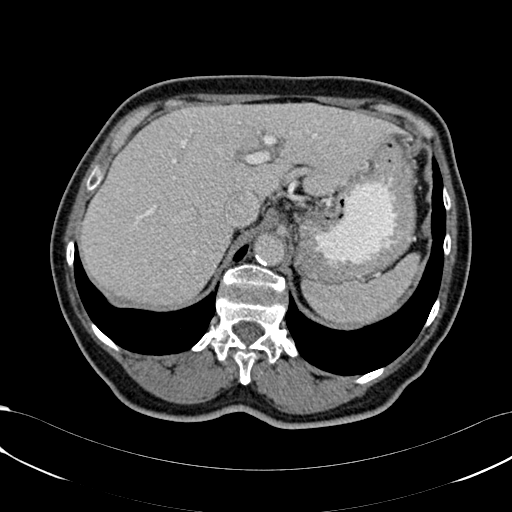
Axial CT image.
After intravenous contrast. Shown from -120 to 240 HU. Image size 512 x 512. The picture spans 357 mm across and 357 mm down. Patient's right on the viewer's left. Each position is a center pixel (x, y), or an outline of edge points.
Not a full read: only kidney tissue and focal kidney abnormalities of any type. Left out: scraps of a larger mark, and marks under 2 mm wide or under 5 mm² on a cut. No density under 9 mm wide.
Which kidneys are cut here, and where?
The slice lies above the level of the kidneys, by about 4 cm; no kidney tissue is cut.
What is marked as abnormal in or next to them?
None.